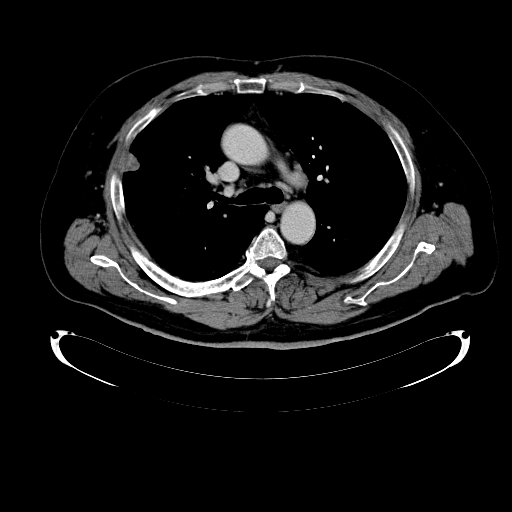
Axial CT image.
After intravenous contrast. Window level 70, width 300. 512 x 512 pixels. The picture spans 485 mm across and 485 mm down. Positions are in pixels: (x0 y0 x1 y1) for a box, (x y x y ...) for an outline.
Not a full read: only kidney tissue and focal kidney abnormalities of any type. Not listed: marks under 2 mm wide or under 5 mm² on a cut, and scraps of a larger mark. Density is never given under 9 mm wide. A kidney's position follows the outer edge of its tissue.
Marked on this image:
The slice lies above the level of the kidneys, by roughly 18 cm; no kidney tissue is cut.